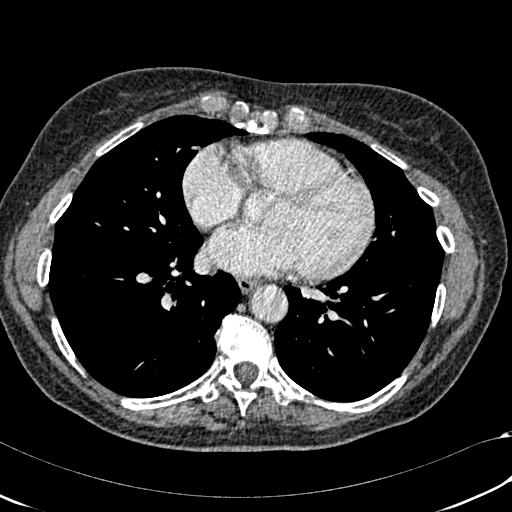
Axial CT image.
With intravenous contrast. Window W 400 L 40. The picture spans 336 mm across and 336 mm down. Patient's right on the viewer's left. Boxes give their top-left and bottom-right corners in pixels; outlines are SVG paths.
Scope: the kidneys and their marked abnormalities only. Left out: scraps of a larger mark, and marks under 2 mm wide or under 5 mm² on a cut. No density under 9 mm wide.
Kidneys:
The slice lies above the level of the kidneys, by roughly 10 cm; no kidney tissue is cut.